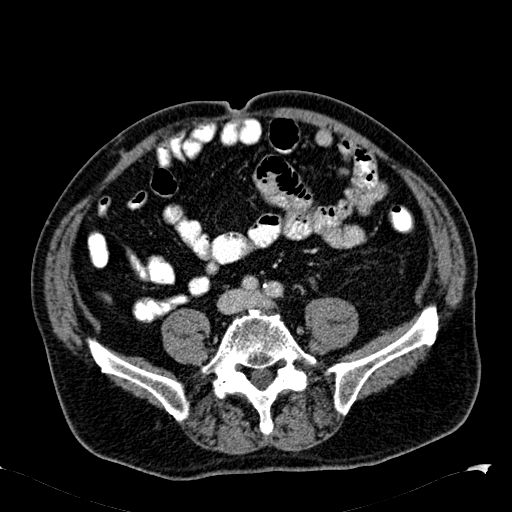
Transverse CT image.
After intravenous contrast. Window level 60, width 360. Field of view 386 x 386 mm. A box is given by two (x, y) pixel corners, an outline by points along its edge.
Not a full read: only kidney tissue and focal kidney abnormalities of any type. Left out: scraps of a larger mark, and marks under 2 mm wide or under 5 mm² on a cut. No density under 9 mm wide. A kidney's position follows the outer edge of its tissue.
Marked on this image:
The slice lies below the level of the kidney, by less than 3 cm; no kidney tissue is cut.